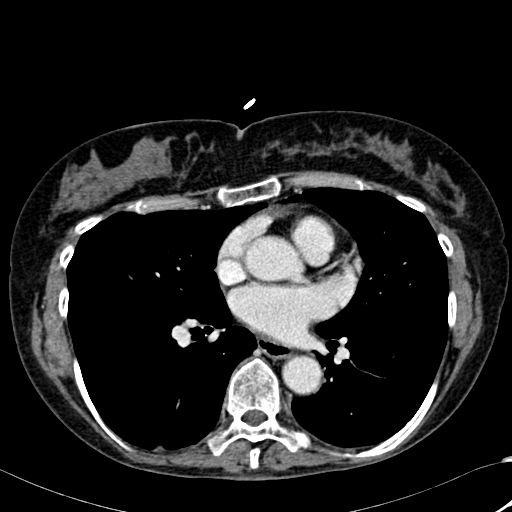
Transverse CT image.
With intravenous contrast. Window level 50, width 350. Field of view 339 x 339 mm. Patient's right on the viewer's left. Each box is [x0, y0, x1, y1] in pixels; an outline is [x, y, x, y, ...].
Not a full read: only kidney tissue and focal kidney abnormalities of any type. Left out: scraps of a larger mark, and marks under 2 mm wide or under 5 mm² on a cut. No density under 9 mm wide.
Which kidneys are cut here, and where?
No kidney is on this slice, which lies roughly 11 cm above the level of the kidney.
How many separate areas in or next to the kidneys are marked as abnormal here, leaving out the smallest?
None.